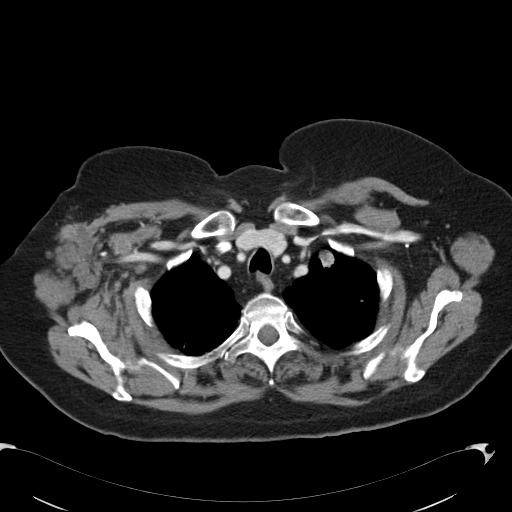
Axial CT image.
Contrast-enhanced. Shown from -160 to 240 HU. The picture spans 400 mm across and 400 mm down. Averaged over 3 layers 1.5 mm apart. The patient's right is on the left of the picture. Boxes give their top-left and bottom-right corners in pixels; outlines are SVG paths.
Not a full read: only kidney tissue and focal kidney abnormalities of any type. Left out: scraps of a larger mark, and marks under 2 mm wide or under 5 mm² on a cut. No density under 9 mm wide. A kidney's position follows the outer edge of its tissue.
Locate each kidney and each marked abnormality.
The slice lies above the level of the kidneys, by roughly 22 cm; no kidney tissue is cut.